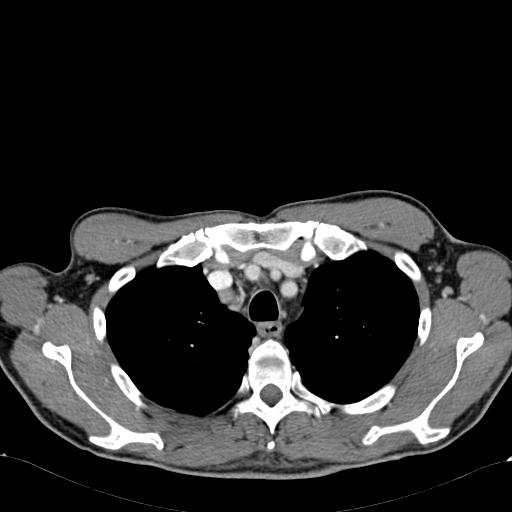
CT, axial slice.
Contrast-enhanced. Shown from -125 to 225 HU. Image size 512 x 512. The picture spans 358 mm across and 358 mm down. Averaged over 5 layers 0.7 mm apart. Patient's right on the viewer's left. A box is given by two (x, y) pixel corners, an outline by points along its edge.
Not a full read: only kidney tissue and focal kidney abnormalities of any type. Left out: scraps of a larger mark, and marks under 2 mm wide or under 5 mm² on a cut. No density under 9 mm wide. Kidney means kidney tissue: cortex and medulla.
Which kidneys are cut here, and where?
This slice is roughly 22 cm above the level of the kidney and shows no kidney.
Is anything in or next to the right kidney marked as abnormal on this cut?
No.
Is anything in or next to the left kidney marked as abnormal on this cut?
No.